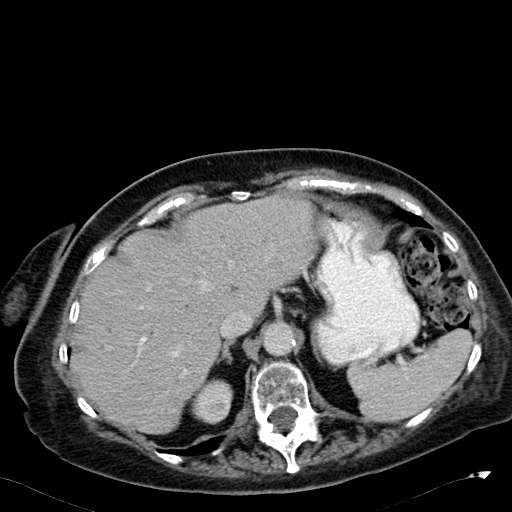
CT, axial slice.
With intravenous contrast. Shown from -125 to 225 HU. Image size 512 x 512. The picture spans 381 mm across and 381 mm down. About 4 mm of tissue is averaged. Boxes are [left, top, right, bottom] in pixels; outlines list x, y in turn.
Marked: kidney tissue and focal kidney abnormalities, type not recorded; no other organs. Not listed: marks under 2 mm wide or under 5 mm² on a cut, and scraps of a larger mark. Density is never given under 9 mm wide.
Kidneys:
Right kidney tissue: [190, 378, 235, 426]; the slice crosses its upper pole. The left kidney is not seen on this cut.
The right kidney shows no marked focal abnormality here.